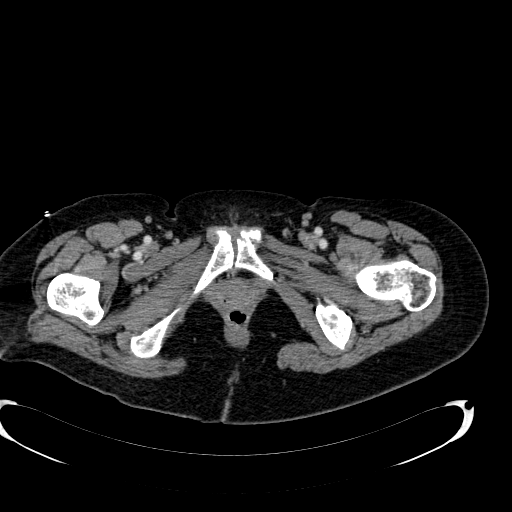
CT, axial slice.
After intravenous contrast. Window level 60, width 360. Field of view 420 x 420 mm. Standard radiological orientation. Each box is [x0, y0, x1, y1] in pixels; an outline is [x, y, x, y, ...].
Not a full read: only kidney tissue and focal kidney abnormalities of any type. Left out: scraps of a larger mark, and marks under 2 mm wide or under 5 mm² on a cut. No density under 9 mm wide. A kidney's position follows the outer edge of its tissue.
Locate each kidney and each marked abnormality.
No kidney is on this slice, which lies about 22 cm below the level of the kidneys.